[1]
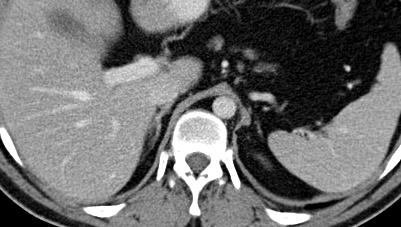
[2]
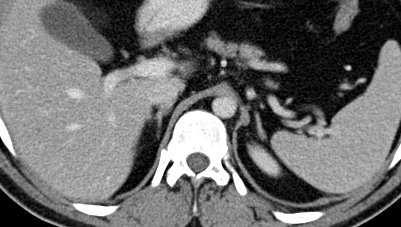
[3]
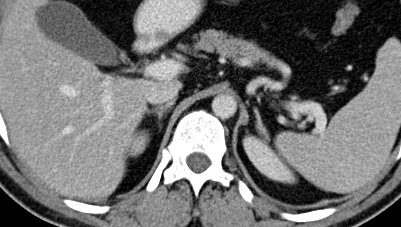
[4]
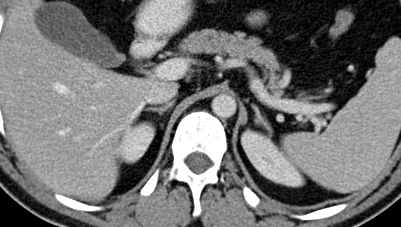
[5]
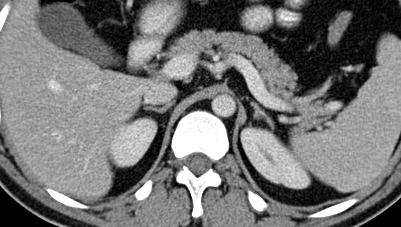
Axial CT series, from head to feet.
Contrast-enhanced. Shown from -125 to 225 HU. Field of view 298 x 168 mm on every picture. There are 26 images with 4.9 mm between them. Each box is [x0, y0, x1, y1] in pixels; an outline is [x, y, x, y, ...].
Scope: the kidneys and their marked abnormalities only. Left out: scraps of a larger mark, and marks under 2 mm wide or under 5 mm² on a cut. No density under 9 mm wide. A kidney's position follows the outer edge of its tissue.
Left kidney: first seen on image 2. Right kidney: first seen on image 3. On image 4, right kidney [118, 121, 155, 162] and left kidney [239, 131, 304, 189]. No focal lesion is marked on images 1 to 5.
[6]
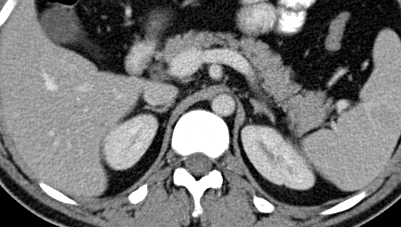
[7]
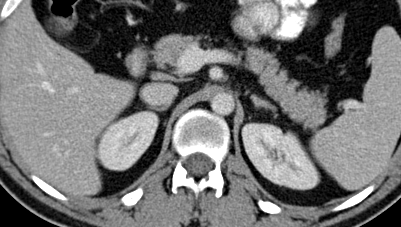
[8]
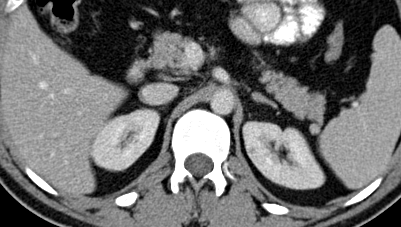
On image 6, right kidney [102, 112, 160, 172] and left kidney [240, 125, 315, 192].
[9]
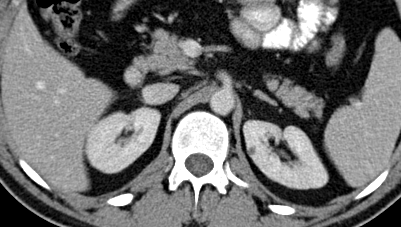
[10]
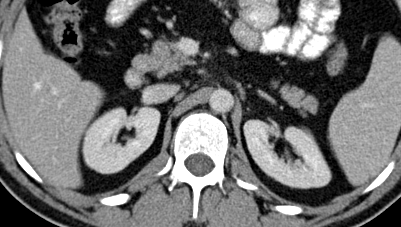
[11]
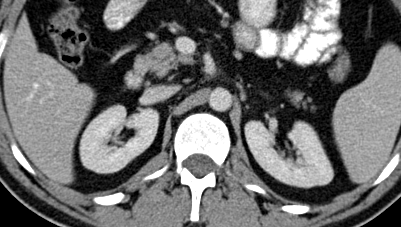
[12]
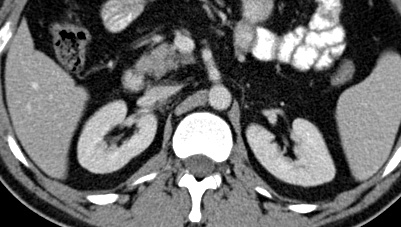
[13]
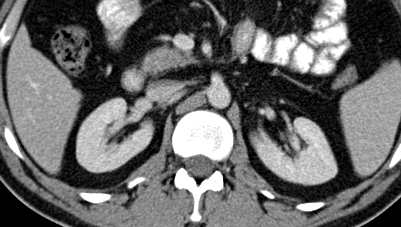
On image 11, right kidney [78, 103, 161, 176] and left kidney [243, 119, 334, 189]. 0.7 x 0.6 cm focal lesion of the left kidney, medial upper third, seen on image 9, [246, 145, 257, 156].
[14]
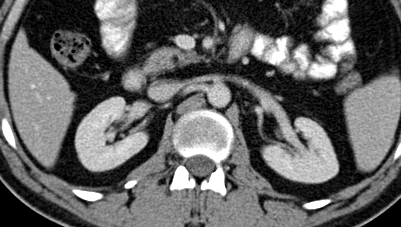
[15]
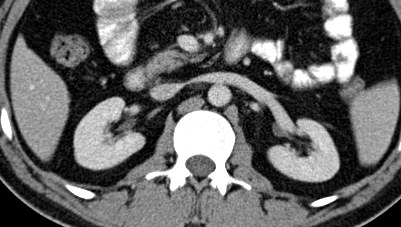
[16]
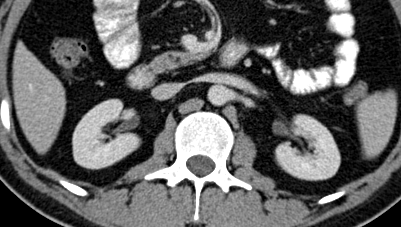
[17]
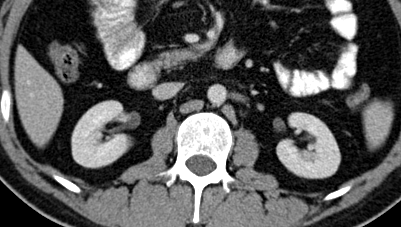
On image 14, right kidney [74, 95, 148, 174] and left kidney [261, 116, 341, 185]. No focal lesion is marked on images 14 to 17.
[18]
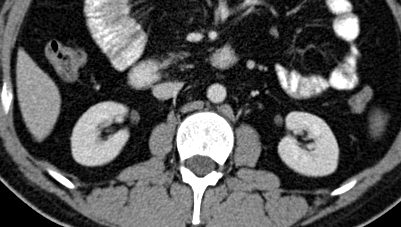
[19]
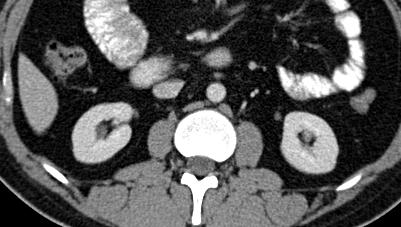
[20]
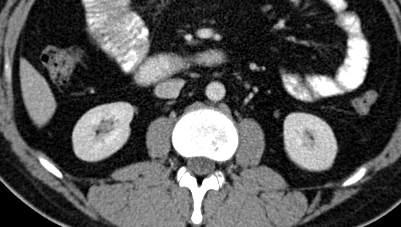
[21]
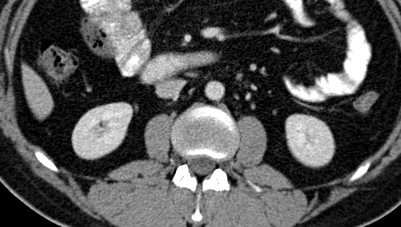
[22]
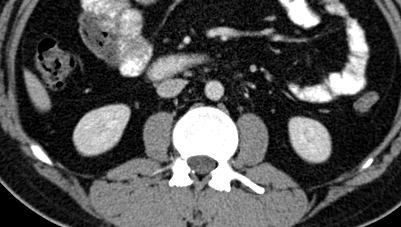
Image 21: right kidney [70, 100, 135, 160] and left kidney [284, 112, 336, 168]. No focal lesion is marked on images 18 to 22.
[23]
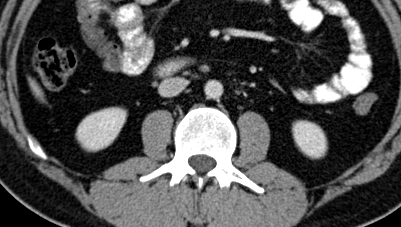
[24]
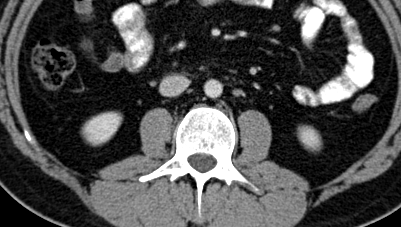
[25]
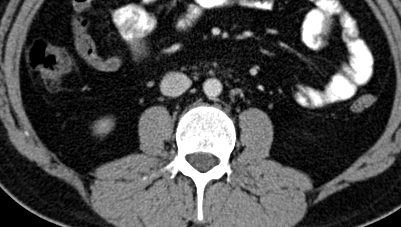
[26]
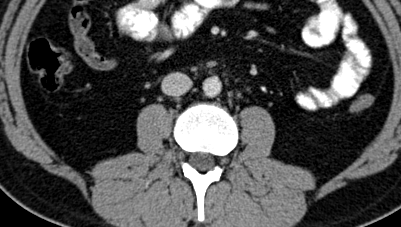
No focal lesion is marked on images 23 to 26. Left kidney: last seen on image 24. Right kidney: last seen on image 25.
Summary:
The right kidney measures about 11.5 cm from pole to pole (tissue volume about 130 mL), with no marked focal lesions.
The left kidney measures about 12 cm from pole to pole (tissue volume about 150 mL), with one marked focal lesion.